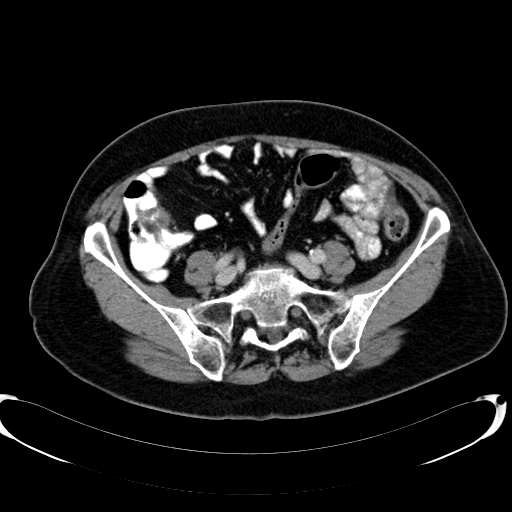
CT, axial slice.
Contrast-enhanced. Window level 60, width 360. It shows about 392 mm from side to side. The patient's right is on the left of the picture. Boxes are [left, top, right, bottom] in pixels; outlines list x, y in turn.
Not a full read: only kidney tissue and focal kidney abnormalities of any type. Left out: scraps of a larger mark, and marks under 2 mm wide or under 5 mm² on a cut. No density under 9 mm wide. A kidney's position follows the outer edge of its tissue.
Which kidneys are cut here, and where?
No kidney is on this slice, which lies about 6 cm below the level of the kidneys.
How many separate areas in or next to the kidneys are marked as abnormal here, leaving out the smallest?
None.